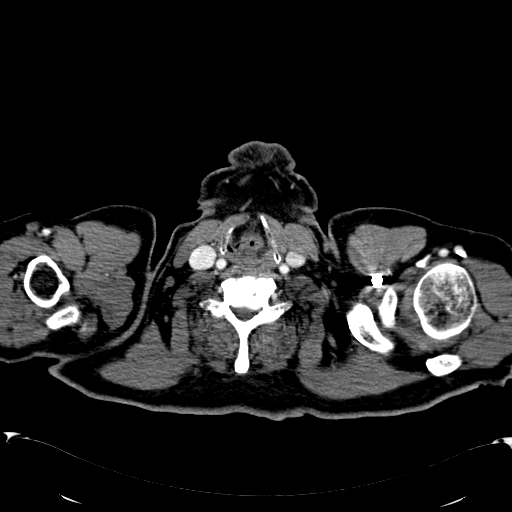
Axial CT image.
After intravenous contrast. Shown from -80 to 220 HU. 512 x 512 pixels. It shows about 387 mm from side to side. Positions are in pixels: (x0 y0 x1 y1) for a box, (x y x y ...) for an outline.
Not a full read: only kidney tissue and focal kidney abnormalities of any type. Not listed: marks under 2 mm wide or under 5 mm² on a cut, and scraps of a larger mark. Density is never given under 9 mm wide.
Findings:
The slice lies above the level of the kidneys, by about 28 cm; no kidney tissue is cut.